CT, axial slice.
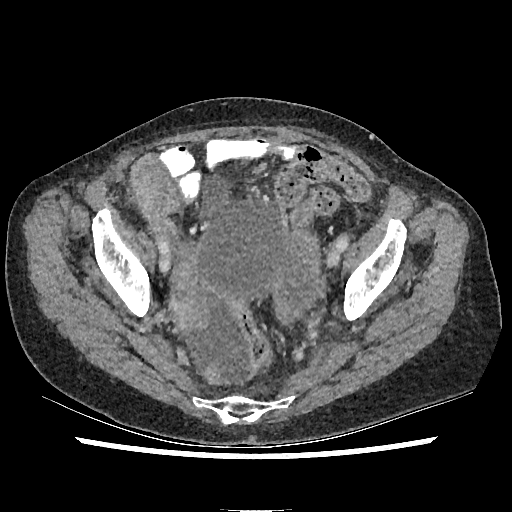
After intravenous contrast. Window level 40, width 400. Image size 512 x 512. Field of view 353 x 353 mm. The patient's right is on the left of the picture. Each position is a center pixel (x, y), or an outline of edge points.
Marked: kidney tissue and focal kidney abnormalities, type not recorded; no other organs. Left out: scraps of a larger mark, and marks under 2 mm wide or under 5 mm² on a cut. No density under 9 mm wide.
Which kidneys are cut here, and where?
This slice is about 11 cm below the level of the kidneys and shows no kidney.
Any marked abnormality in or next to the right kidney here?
No.
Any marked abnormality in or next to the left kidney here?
No.